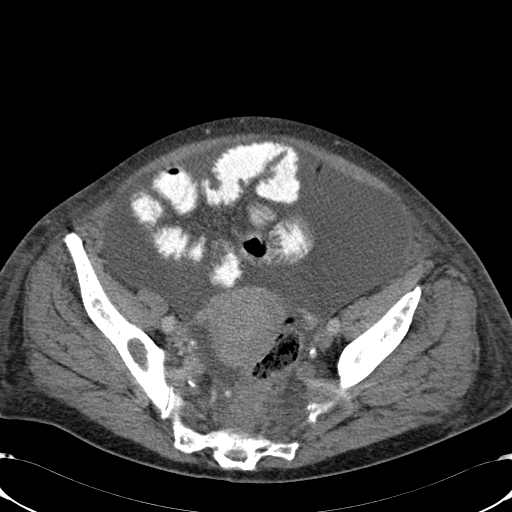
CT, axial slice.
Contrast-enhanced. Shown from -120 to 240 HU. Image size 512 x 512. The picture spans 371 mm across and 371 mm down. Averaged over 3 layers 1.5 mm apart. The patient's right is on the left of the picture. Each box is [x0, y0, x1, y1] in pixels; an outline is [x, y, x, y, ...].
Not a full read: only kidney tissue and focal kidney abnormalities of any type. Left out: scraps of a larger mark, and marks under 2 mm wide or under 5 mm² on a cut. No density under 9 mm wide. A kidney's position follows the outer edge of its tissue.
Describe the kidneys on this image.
No kidney is on this slice, which lies roughly 9 cm below the level of the kidneys.